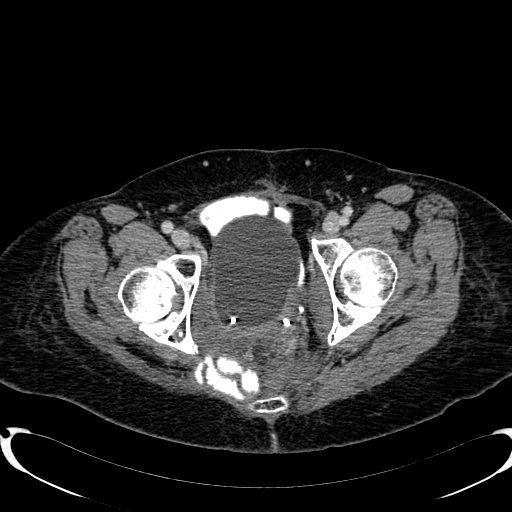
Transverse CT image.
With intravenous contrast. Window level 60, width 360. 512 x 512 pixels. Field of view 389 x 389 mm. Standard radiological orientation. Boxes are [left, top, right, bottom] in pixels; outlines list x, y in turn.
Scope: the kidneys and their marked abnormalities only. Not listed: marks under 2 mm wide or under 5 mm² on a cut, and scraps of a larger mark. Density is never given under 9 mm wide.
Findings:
The slice lies below the level of the kidneys, by roughly 17 cm; no kidney tissue is cut.